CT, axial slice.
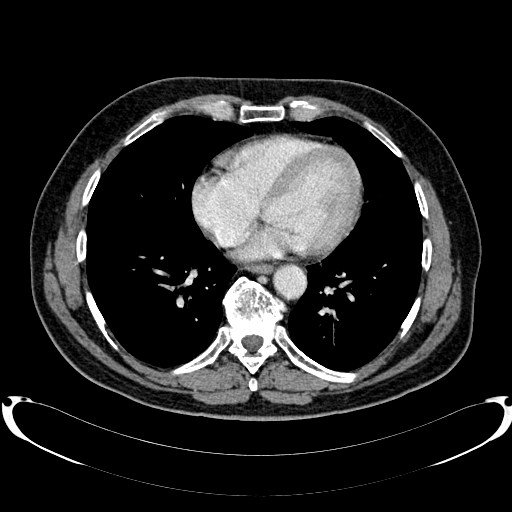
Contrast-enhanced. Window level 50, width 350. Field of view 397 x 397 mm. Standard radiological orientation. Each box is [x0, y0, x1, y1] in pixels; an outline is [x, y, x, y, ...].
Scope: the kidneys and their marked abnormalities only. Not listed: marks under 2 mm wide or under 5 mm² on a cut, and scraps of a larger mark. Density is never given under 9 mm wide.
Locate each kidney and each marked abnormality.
No kidney is on this slice, which lies about 11 cm above the level of the kidneys.